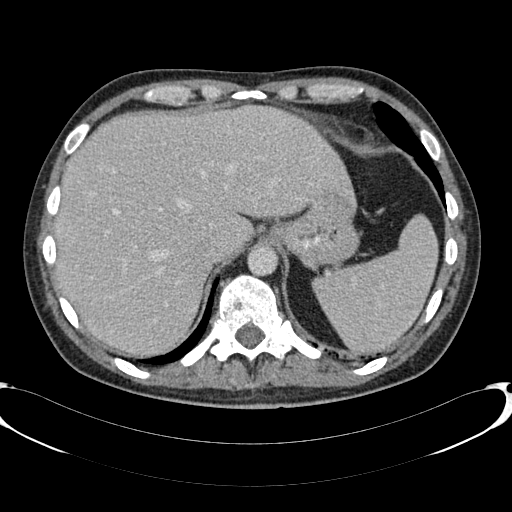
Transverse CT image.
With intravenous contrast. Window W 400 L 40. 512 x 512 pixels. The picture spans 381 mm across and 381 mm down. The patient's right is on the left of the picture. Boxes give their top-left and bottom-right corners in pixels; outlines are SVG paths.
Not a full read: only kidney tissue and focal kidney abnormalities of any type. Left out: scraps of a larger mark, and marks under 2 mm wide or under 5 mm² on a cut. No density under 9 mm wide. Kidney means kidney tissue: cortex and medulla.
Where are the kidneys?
This slice is less than 3 cm above the level of the kidneys and shows no kidney.
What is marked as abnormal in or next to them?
None.